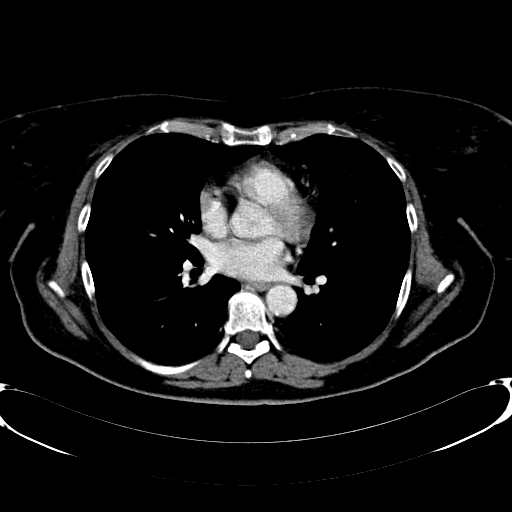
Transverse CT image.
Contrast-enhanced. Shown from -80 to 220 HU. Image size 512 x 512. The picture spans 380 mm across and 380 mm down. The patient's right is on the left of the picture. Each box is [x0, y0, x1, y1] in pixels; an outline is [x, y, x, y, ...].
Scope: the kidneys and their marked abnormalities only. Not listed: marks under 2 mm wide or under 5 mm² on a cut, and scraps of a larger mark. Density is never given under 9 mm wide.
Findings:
No kidney is on this slice, which lies roughly 13 cm above the level of the kidney.